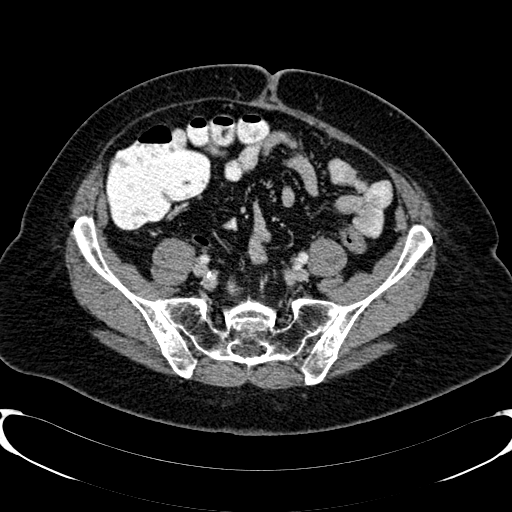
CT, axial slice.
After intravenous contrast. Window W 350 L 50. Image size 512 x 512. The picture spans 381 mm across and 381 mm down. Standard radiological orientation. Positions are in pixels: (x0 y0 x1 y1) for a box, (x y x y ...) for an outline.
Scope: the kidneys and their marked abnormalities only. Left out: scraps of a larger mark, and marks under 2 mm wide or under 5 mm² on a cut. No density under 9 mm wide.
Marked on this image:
No kidney is on this slice, which lies about 7 cm below the level of the kidneys.